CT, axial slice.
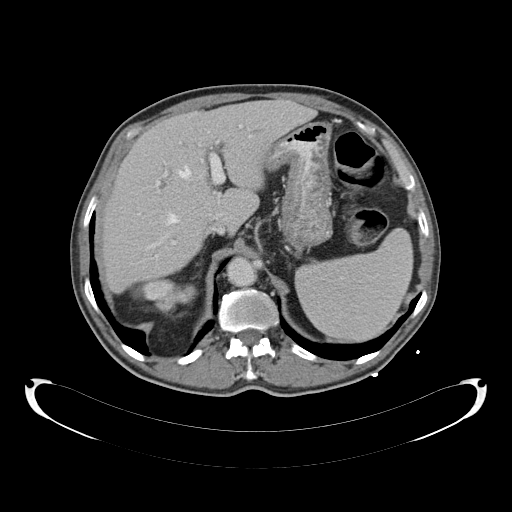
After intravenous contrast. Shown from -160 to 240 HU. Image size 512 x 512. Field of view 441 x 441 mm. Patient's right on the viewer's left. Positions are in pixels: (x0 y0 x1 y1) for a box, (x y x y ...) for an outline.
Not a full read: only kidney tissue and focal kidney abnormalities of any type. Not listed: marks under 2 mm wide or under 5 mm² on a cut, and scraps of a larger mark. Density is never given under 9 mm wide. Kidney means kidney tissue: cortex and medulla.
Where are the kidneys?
Right kidney tissue: outline (156 280 170 280 180 286 192 285 196 288 196 297 192 303 178 304 171 311 161 312 155 307 153 301 144 299 146 294 142 286 144 283). No left kidney on this image.
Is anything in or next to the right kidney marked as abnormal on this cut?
Yes. Focal abnormality of the right kidney, at (129 283 147 301); seen only at its margin on this cut.
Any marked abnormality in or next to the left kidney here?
No.